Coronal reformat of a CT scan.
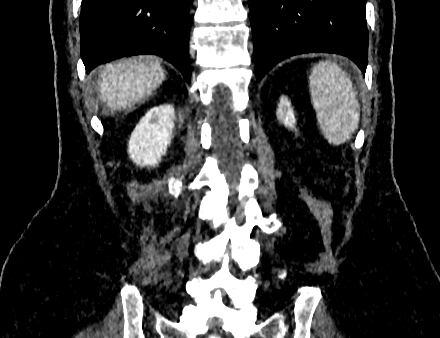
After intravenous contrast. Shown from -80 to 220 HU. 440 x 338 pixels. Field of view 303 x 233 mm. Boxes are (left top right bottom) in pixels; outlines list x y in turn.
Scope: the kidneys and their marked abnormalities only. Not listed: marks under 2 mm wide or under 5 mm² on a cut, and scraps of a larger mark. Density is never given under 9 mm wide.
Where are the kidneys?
Right kidney (128 104 177 165). Left kidney (276 96 296 129).
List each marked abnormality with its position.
No lesion is recorded in either kidney on this cut.